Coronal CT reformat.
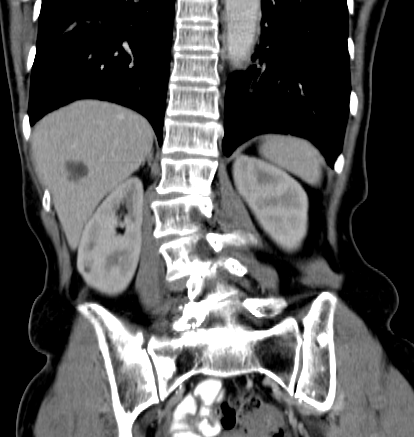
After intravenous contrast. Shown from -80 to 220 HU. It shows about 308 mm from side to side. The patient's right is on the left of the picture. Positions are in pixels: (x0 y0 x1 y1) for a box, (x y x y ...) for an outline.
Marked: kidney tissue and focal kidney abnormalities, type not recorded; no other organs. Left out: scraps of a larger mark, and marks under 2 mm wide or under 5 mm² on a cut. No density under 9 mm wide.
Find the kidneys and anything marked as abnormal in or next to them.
Right kidney tissue: (75 175 146 297). Left kidney (230 151 310 253).
6 x 4 mm abnormality of the right kidney, lateral lower third, at (83 265 91 275).
No focal abnormality is marked in the left kidney on this image.